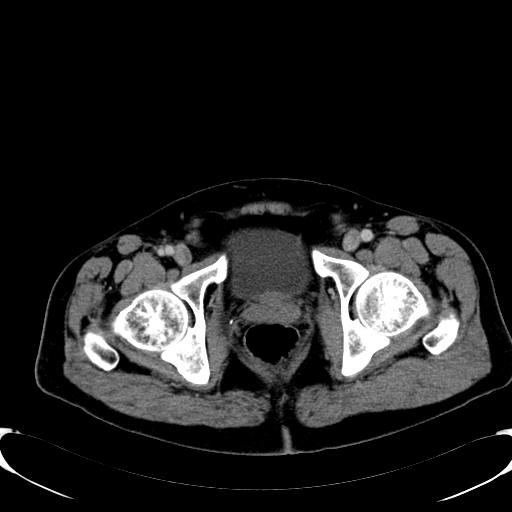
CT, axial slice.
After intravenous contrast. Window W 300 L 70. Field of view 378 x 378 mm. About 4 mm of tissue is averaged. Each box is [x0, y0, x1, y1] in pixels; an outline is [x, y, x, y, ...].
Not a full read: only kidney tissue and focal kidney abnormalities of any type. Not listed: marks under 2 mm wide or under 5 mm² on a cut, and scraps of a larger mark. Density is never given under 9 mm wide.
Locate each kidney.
The slice lies below the level of the kidney, by about 15 cm; no kidney tissue is cut.
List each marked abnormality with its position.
None.